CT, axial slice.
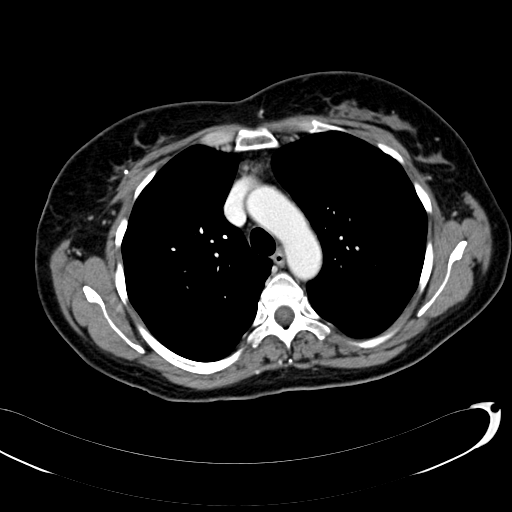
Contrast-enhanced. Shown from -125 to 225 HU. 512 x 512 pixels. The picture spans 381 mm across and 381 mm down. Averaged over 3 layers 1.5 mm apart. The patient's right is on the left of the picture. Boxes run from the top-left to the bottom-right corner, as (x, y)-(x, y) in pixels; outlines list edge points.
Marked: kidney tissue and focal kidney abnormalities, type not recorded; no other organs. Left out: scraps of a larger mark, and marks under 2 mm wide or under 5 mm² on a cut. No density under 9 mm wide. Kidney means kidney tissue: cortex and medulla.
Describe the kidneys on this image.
No kidney is on this slice, which lies about 20 cm above the level of the kidneys.